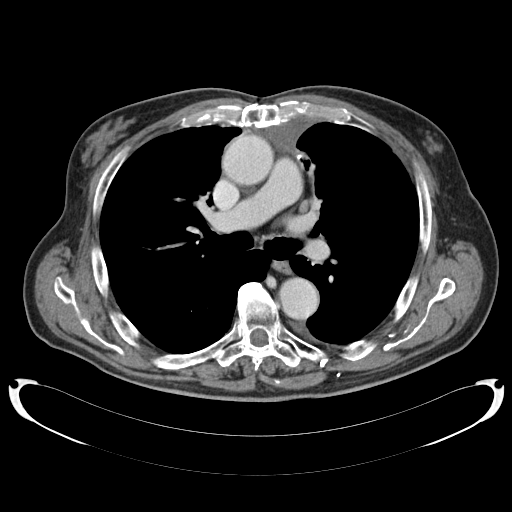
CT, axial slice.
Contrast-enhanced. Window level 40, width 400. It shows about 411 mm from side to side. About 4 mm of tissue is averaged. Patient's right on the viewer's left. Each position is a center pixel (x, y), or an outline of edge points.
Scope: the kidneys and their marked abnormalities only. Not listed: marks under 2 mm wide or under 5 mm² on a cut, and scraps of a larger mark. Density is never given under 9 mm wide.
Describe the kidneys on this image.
The slice lies above the level of the kidneys, by roughly 16 cm; no kidney tissue is cut.